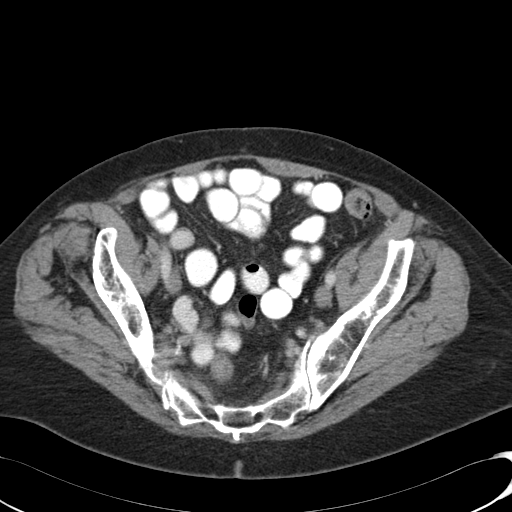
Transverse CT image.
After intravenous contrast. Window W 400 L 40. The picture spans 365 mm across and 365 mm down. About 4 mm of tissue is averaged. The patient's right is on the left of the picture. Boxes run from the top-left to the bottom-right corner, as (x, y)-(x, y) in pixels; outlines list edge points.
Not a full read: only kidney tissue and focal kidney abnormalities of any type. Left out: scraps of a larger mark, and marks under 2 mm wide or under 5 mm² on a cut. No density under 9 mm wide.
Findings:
No kidney is on this slice, which lies about 9 cm below the level of the kidneys.